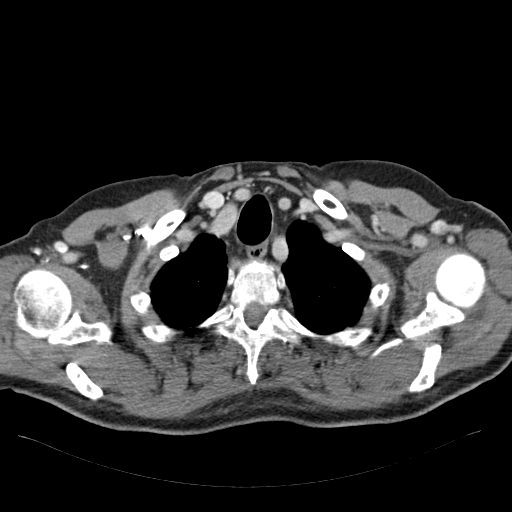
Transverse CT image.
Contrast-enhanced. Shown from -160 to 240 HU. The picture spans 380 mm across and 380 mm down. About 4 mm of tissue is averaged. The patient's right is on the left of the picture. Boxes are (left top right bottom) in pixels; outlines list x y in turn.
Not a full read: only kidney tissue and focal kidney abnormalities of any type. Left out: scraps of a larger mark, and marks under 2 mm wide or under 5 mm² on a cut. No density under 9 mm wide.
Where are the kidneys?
The slice lies above the level of the kidneys, by about 25 cm; no kidney tissue is cut.
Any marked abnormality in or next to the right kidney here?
No.
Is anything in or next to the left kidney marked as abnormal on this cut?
No.